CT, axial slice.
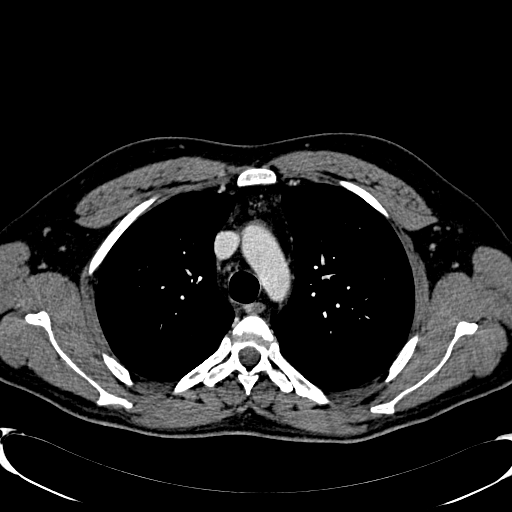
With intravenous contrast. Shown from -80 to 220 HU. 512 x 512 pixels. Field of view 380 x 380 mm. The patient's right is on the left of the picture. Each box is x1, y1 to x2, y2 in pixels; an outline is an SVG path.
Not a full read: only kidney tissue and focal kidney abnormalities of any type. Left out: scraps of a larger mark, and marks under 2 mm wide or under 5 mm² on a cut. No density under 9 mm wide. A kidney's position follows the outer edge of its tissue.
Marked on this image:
This slice is about 18 cm above the level of the kidneys and shows no kidney.